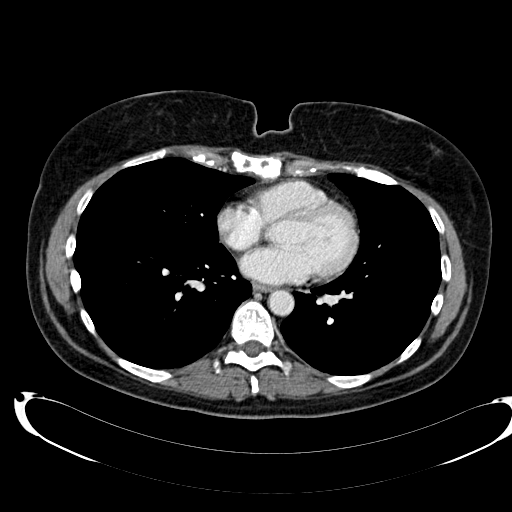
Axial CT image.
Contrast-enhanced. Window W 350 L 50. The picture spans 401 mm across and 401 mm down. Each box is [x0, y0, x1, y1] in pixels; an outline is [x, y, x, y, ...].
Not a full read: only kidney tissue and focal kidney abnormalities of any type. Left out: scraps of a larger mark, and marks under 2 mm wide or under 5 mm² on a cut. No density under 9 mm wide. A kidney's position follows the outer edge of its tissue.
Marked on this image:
This slice is roughly 11 cm above the level of the kidneys and shows no kidney.